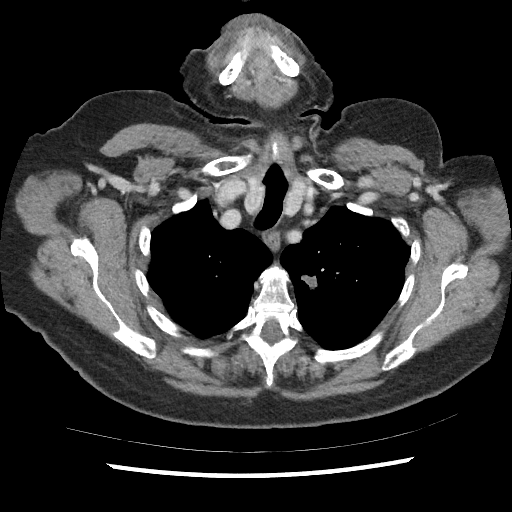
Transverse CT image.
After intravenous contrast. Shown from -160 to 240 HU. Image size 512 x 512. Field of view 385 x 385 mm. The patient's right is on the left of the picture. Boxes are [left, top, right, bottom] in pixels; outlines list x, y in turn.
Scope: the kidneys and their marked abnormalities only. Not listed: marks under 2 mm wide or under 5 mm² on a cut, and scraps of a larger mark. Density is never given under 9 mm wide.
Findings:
The slice lies above the level of the kidneys, by roughly 17 cm; no kidney tissue is cut.